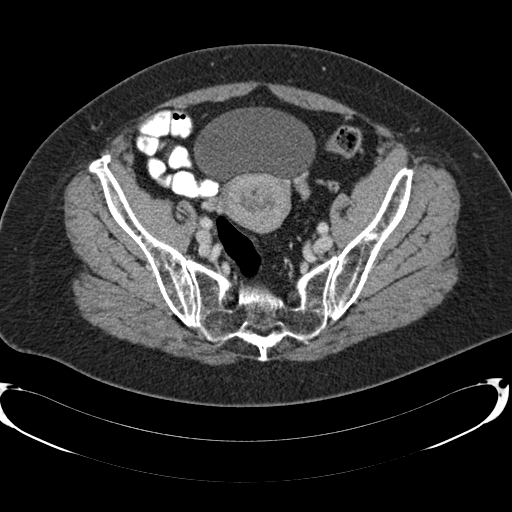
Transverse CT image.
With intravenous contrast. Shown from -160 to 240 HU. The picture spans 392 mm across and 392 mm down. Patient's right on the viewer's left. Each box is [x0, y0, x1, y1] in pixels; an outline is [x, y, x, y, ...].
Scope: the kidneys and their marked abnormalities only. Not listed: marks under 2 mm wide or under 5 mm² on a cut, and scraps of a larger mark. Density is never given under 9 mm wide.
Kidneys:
This slice is roughly 9 cm below the level of the kidneys and shows no kidney.